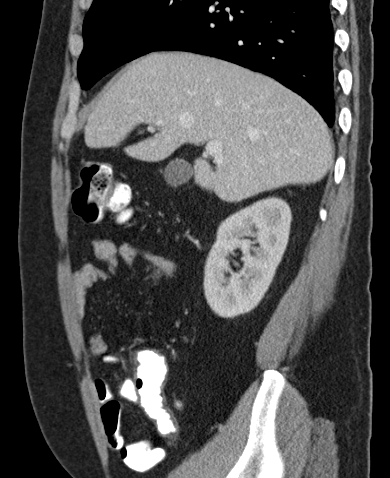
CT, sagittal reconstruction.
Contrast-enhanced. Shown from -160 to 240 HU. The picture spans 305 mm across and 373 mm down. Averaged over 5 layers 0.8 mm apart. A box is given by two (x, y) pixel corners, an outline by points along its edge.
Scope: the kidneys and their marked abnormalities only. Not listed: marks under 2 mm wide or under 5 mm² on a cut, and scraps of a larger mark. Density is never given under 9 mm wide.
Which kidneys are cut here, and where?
Right kidney tissue: (202, 196)-(293, 320).
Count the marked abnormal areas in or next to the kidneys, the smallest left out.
None.
The right kidney shows no marked abnormality here.